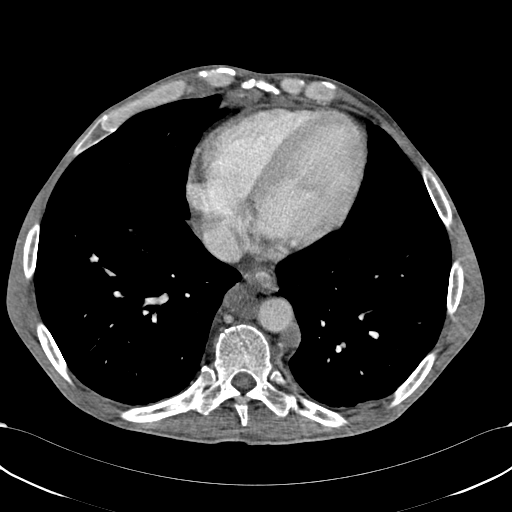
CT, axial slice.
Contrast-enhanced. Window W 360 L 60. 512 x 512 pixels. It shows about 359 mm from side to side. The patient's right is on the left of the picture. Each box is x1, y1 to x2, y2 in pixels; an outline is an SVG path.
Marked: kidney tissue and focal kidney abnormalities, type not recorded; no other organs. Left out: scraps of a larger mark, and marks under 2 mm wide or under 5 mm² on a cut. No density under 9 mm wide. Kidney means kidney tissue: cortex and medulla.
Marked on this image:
The slice lies above the level of the kidney, by roughly 12 cm; no kidney tissue is cut.